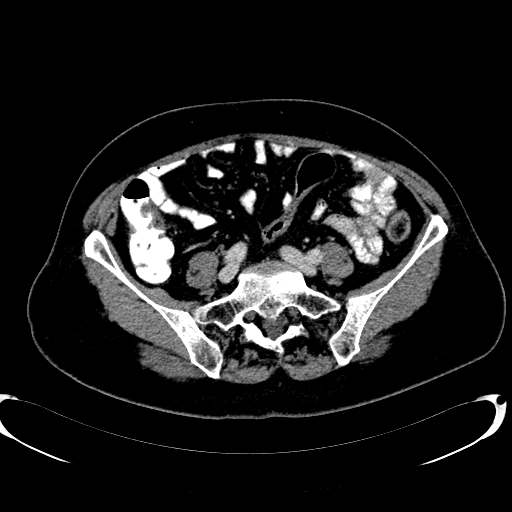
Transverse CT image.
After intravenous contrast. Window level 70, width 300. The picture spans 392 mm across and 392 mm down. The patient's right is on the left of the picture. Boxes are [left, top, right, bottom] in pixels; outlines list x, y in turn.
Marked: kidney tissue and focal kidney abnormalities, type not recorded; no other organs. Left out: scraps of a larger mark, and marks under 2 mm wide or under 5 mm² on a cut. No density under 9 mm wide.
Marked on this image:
This slice is roughly 5 cm below the level of the kidneys and shows no kidney.